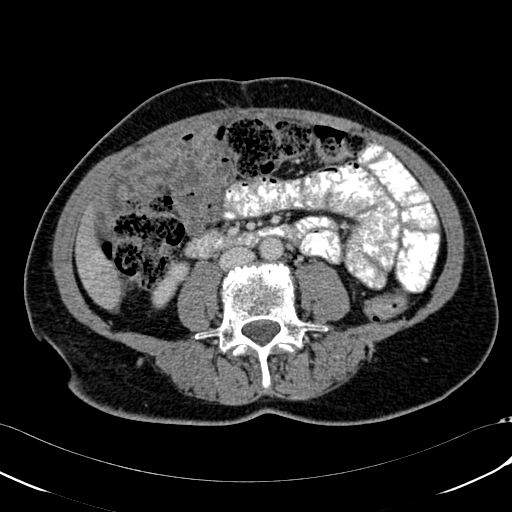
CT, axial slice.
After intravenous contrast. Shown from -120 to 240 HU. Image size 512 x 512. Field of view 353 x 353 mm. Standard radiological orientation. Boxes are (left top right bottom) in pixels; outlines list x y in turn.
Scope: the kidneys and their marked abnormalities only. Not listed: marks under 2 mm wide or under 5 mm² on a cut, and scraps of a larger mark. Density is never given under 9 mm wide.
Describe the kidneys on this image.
Right kidney (151 262 191 308), cut through its lower pole. The left kidney is not seen on this cut.
No abnormality is recorded in the right kidney on this cut.